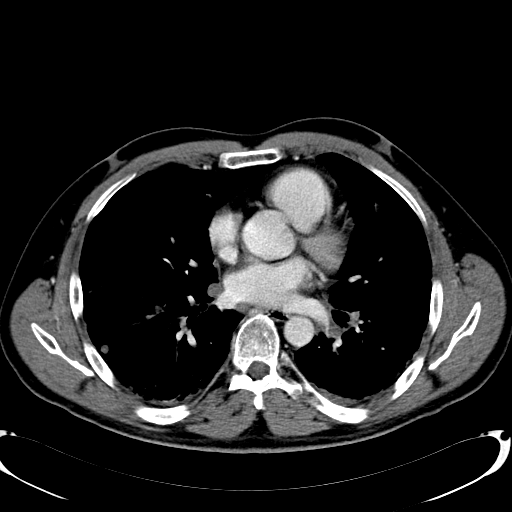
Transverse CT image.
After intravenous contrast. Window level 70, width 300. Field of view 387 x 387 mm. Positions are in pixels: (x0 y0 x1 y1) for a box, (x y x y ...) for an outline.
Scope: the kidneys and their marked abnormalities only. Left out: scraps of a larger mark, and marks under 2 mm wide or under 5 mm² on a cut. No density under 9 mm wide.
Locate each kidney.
This slice is about 11 cm above the level of the kidney and shows no kidney.
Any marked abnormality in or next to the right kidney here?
No.
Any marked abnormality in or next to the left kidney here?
No.